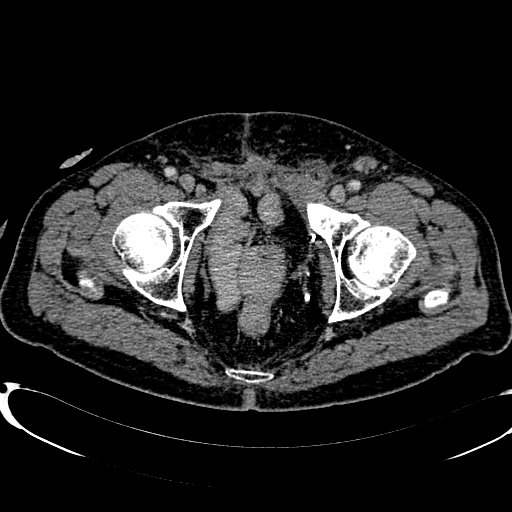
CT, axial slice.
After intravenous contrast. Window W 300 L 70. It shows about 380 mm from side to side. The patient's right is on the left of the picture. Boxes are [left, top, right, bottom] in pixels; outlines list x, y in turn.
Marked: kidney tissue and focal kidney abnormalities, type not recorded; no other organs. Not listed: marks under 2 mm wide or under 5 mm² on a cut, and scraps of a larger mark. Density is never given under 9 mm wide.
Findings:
No kidney is on this slice, which lies roughly 14 cm below the level of the kidney.